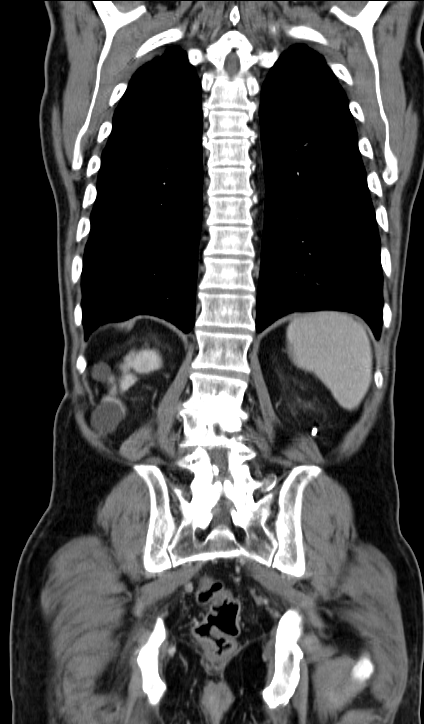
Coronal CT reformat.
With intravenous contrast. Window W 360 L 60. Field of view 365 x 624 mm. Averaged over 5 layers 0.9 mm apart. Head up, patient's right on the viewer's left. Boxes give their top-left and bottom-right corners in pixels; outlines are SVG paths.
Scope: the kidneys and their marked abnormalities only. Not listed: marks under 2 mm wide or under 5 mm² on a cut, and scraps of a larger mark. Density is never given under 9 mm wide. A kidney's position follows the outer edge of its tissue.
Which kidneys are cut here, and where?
Right kidney tissue: outline M147 350H154L158 353L160 357V368L158 370L141 373L136 379L137 380L127 391L120 393L118 398L121 400L123 406H119L117 403L112 401L104 402L102 400L113 387L111 377L116 376L121 372L119 368L121 364L124 362L123 358L127 354H134L140 351Z. No left kidney on this image.
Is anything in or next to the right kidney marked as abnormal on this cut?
Yes. Abnormality of the right kidney, 32 by 26 mm, outline M106 401L117 402L122 407L123 416L118 428L113 433L108 435H97L96 430L91 425L92 412L99 407L101 402Z; mean about 5 HU, close to water in density, hypodense to the adjacent parenchyma (50 HU). The right kidney has an abnormality of 19 by 17 mm, lateral part, outline M100 361L106 362L111 369V376L109 381L106 383L100 381H95L92 376V369L94 364Z; average density 5 HU, near water density. Right renal abnormality, at x1=134 y1=347 x2=145 y2=353. Abnormality of the right kidney, at x1=142 y1=342 x2=151 y2=348.
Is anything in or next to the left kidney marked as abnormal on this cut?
No.